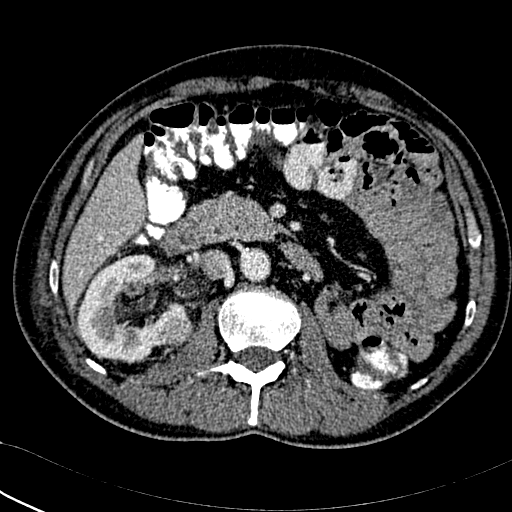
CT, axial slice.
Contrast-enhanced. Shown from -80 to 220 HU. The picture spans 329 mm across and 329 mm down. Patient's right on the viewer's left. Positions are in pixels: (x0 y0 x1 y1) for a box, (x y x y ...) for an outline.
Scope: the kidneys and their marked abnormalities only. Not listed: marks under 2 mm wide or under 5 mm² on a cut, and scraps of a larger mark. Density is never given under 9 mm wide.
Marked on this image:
Right kidney tissue: outline (134 255 143 255 151 258 154 262 153 271 140 294 135 296 133 295 121 297 120 294 119 297 113 298 114 317 122 324 127 326 142 326 149 324 153 325 163 314 164 310 169 303 175 302 178 304 183 304 183 311 185 317 187 319 189 316 190 322 183 322 177 318 172 320 168 323 166 327 166 335 172 344 151 347 149 356 146 356 141 361 125 362 94 354 94 352 88 347 83 339 81 339 81 335 77 329 77 318 81 308 81 303 83 299 89 294 90 288 96 277 105 272 111 265 117 261 125 257). The left renal fossa holds no kidney.
The right kidney has a focal lesion of 1.7 x 1.6 cm, medial part, at (165 317 193 343); attenuation near 105 HU, hypodense to the adjacent parenchyma (140 HU).